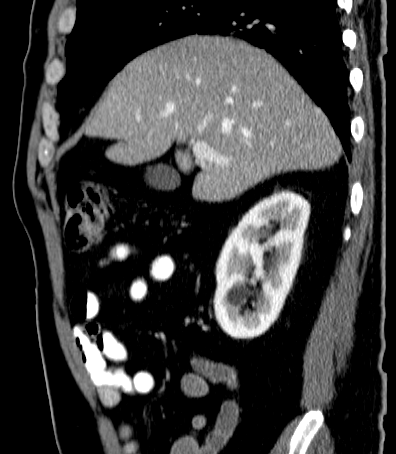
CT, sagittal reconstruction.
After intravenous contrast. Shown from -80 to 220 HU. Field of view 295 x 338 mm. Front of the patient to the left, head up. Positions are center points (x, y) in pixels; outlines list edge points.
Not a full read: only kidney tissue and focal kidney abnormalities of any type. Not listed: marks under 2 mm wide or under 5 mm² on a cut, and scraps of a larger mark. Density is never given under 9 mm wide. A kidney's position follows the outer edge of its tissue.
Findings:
Right kidney tissue: outline (281, 191) (291, 191) (295, 193) (302, 197) (311, 206) (311, 212) (307, 218) (305, 240) (302, 247) (301, 260) (299, 263) (298, 270) (293, 285) (288, 293) (278, 318) (272, 324) (271, 327) (264, 334) (255, 339) (233, 339) (226, 334) (220, 327) (216, 318) (215, 295) (217, 288) (217, 263) (229, 236) (243, 217) (256, 204).
No lesion is recorded in the right kidney on this cut.